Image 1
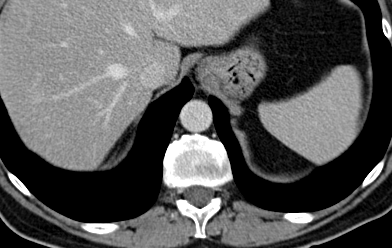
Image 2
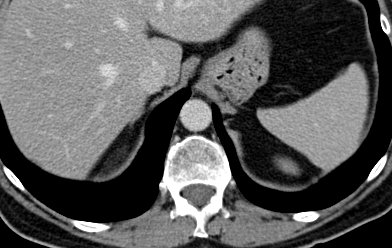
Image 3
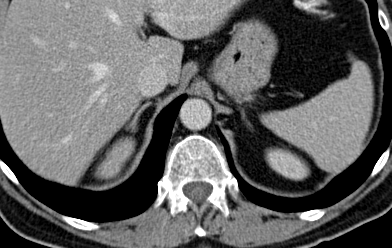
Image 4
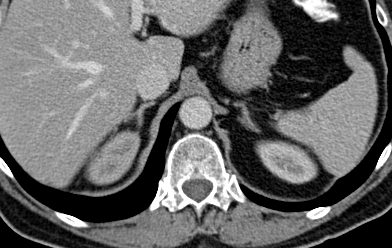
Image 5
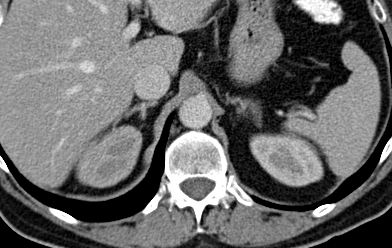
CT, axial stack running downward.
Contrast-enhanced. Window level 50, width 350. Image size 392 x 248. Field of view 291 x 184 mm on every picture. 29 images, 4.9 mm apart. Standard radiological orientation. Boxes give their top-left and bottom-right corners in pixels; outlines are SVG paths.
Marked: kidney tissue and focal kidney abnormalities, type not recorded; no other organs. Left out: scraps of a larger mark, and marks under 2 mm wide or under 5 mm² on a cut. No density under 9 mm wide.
The left kidney comes into view on image 2. The right kidney comes into view on image 3. On image 5, right kidney x1=75 y1=125 x2=144 y2=189 and left kidney x1=248 y1=134 x2=325 y2=188. No focal lesion is marked on images 1 to 5.
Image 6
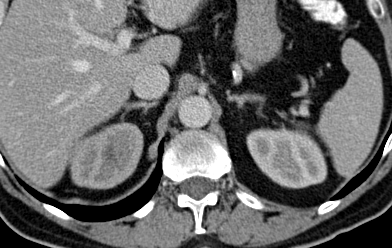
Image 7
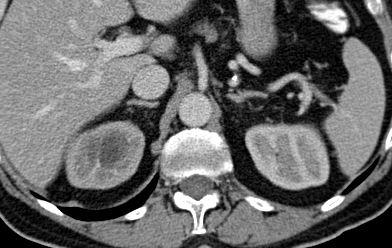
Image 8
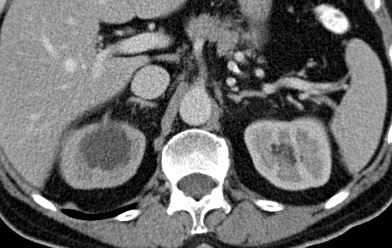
On image 8, right kidney x1=59 y1=123 x2=148 y2=192 and left kidney x1=242 y1=116 x2=333 y2=192. Images 6 to 8: no focal lesion recorded.
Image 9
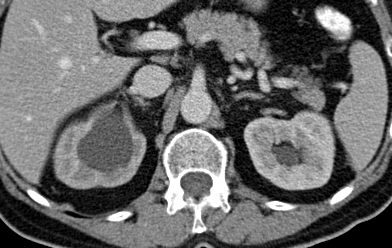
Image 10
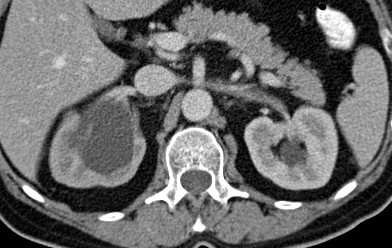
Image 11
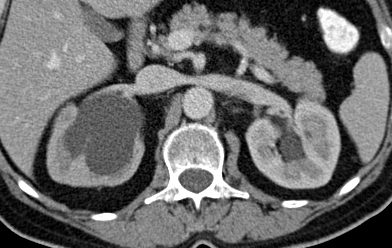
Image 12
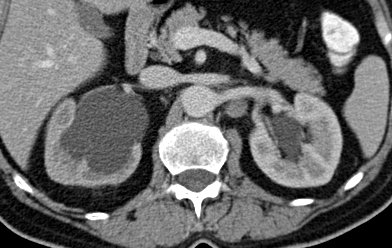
Image 12: right kidney x1=42 y1=97 x2=143 y2=189 and left kidney x1=248 y1=91 x2=345 y2=189. Images 9 to 12: no focal lesion recorded.
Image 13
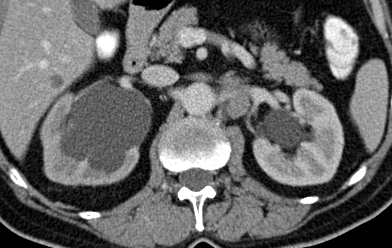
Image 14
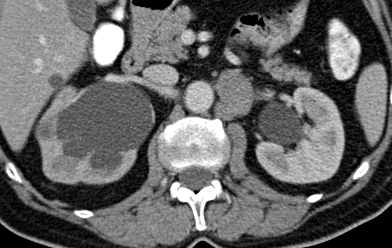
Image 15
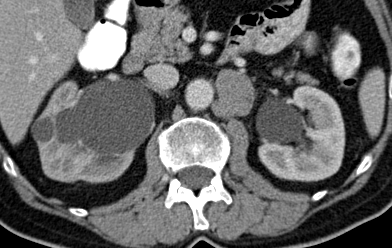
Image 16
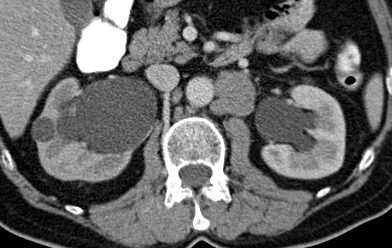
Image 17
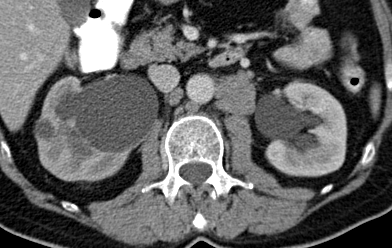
On image 16, right kidney outline M68 78L76 79L78 81L80 93L78 96L69 100L58 111L59 133L70 143L75 144L81 149H86L89 152L101 154L129 152L130 159L124 169L118 175L112 178L104 179L103 181H62L61 179L56 178L45 171L40 162L38 146L36 145V142H47L52 140L55 136V127L53 122L46 117L40 118V115L44 112V107L53 88L60 81Z and left kidney x1=259 y1=82 x2=348 y2=181. The right kidney has a focal lesion of 20 mm, anterolateral part, at the junction of the lower pole and interpolar region, seen from image 14 to 17; on image 16 it is at x1=31 y1=116 x2=56 y2=143; about 5 HU inside, close to water in density, hypodense to the adjacent parenchyma (70 HU).
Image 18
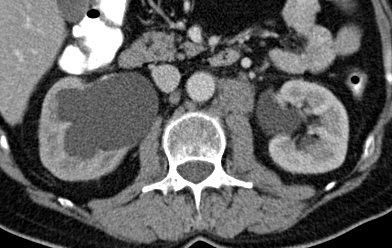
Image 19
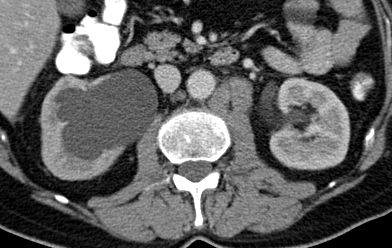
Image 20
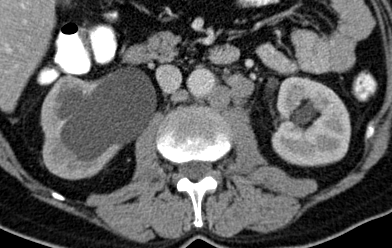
Image 18: right kidney x1=36 y1=74 x2=126 y2=183 and left kidney x1=267 y1=78 x2=350 y2=175.
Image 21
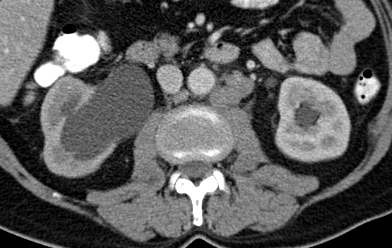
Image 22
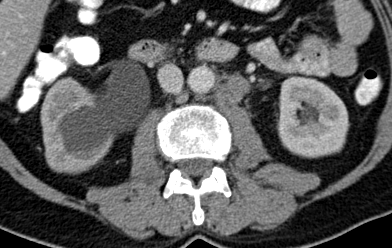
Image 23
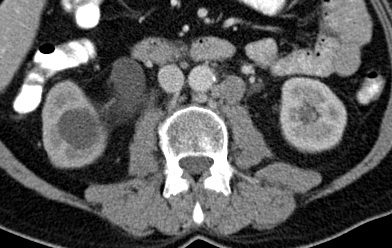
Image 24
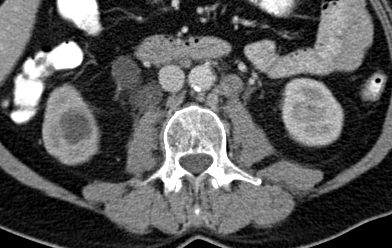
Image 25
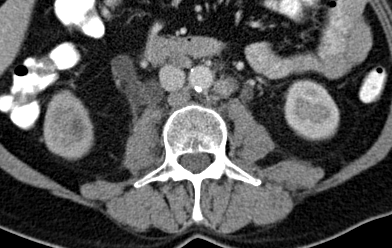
On image 25, right kidney x1=42 y1=90 x2=95 y2=160 and left kidney x1=283 y1=78 x2=341 y2=142. No focal lesion is marked on images 21 to 25.
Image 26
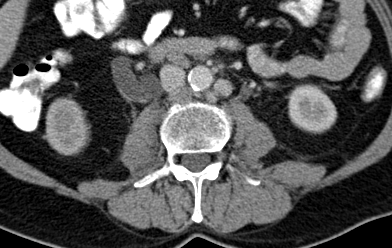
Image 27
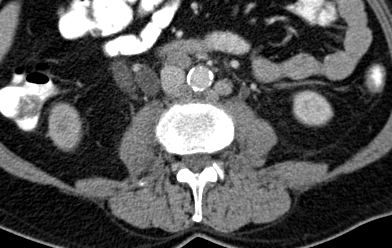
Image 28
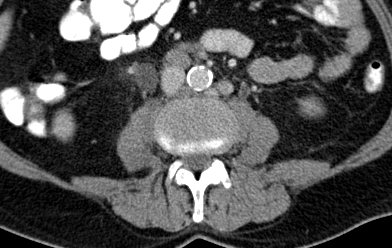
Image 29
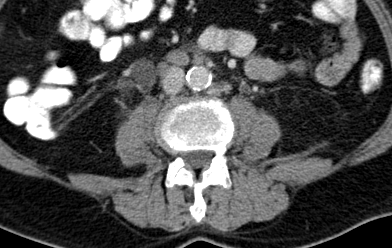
No focal lesion is marked on images 26 to 29. Left kidney: last seen on image 28. The right kidney ends on image 28.
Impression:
Right kidney: about 14 cm long, about 190 mL of kidney tissue, one marked focal lesion.
Left kidney: about 14 cm long, about 260 mL of kidney tissue, no marked focal lesions.